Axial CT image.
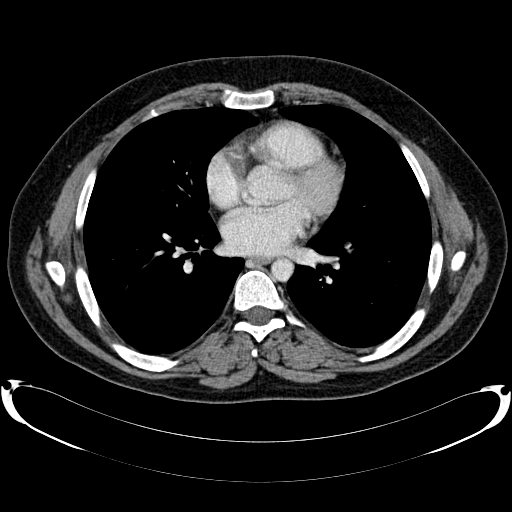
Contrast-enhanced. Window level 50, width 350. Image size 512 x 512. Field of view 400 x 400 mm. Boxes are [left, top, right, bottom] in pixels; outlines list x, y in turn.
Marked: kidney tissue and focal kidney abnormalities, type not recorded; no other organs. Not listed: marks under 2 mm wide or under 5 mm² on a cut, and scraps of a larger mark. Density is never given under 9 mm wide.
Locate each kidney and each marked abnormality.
This slice is roughly 13 cm above the level of the kidneys and shows no kidney.